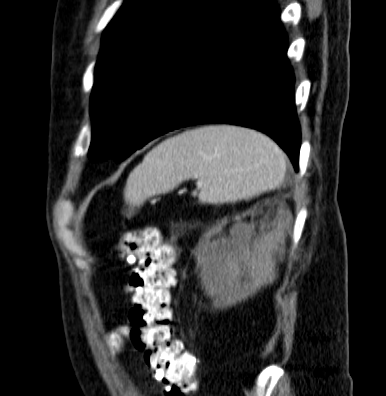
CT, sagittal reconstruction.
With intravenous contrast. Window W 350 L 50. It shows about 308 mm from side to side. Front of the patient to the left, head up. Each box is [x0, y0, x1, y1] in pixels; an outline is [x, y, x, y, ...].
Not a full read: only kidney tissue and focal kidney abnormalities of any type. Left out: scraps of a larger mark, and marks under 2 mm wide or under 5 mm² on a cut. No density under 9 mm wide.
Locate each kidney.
The left renal parenchyma is at [242, 204, 276, 218].
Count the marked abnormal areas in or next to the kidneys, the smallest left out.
One.
- 10.2 x 6.4 cm abnormality of the left kidney, outline [275, 195, 281, 196, 287, 203, 291, 228, 287, 232, 289, 234, 286, 236, 286, 243, 275, 251, 277, 252, 276, 258, 274, 260, 274, 265, 276, 270, 275, 275, 266, 285, 255, 290, 251, 295, 233, 301, 230, 304, 219, 305, 218, 307, 215, 307, 211, 296, 207, 293, 203, 285, 203, 277, 201, 274, 201, 241, 209, 240, 213, 242, 227, 240, 233, 233, 232, 229, 234, 224, 239, 222, 260, 223, 261, 223, 259, 222, 259, 218, 261, 216, 272, 214, 274, 212, 275, 208, 258, 207, 256, 206, 257, 203, 260, 203, 265, 199]; about 30 HU inside.